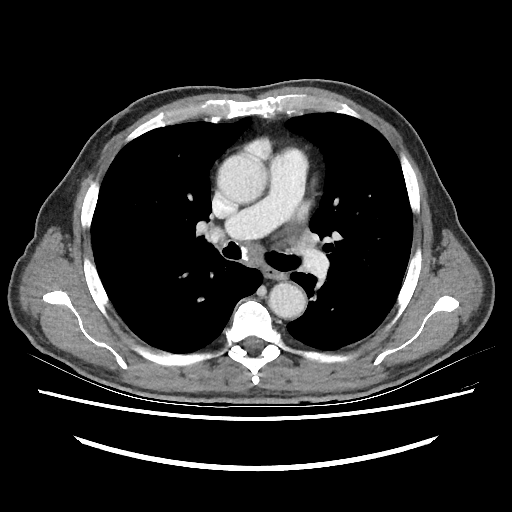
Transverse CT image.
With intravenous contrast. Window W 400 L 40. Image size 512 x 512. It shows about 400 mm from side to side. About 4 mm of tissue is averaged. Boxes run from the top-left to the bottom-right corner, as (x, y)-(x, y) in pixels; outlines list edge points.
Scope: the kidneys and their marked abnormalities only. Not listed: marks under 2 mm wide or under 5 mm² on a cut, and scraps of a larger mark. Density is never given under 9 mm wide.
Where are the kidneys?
This slice is about 13 cm above the level of the kidneys and shows no kidney.
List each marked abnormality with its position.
None.